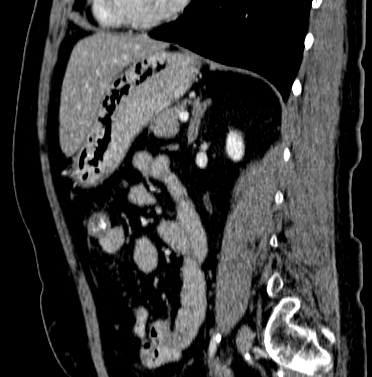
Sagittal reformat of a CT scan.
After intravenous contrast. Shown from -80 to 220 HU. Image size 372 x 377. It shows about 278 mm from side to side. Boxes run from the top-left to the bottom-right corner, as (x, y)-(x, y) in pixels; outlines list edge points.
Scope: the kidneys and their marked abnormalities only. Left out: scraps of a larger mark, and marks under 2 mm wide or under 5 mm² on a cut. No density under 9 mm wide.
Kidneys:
Left kidney tissue: (223, 128)-(248, 162).